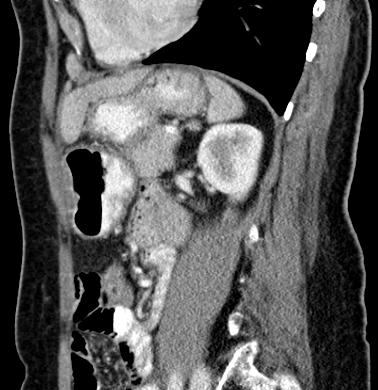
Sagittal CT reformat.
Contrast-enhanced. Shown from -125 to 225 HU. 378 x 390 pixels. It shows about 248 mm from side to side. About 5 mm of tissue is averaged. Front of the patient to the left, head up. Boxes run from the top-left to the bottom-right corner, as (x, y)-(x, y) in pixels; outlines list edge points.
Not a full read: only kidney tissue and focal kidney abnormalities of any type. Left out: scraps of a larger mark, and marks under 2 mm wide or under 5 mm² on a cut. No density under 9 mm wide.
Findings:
Left kidney tissue: outline (222, 123) (244, 123) (253, 126) (261, 132) (263, 138) (263, 144) (258, 159) (259, 167) (257, 170) (257, 176) (253, 187) (243, 198) (237, 201) (233, 201) (227, 195) (222, 193) (209, 183) (205, 178) (204, 173) (197, 161) (200, 145) (203, 141) (206, 132) (211, 127).
No focal lesion is recorded in the left kidney on this cut.